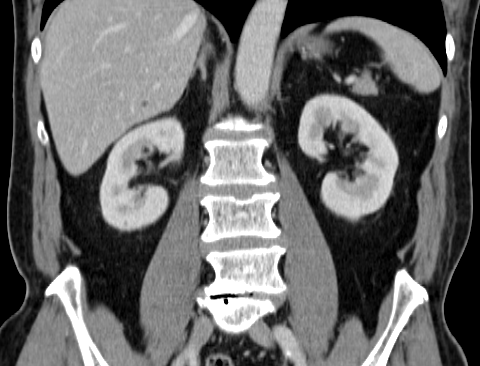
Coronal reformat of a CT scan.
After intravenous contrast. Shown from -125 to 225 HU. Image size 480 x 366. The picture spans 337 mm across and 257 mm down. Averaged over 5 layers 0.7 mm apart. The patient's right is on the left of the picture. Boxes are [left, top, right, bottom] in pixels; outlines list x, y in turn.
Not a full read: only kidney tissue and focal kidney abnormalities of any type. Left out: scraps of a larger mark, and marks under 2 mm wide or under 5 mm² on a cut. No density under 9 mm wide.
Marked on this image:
Right kidney [98, 116, 186, 232]. Left kidney tissue: [296, 92, 401, 222].
The left kidney shows no marked lesion here.